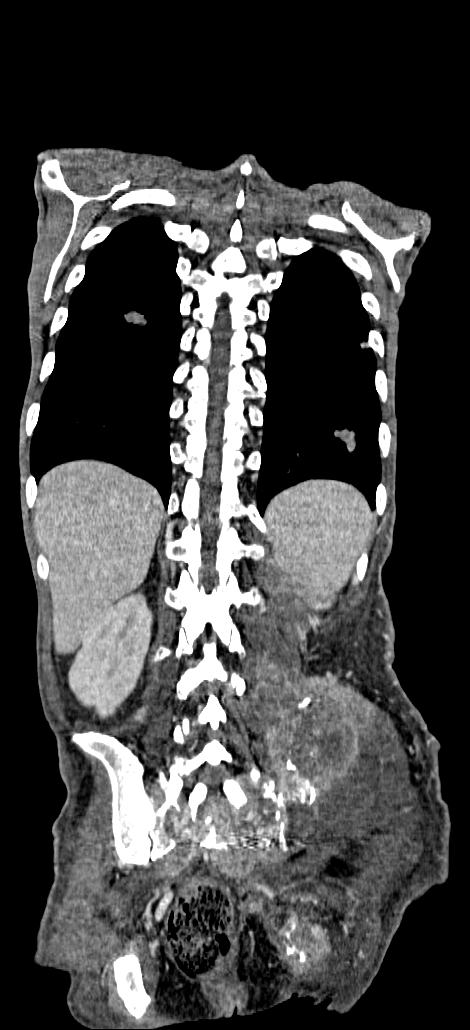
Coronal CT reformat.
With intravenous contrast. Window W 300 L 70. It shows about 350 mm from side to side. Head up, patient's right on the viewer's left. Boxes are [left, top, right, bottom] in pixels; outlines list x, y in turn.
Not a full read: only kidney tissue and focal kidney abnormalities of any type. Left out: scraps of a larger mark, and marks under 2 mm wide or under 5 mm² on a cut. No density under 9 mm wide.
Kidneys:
Right kidney [67, 593, 154, 716]. No left kidney on this image.
No focal abnormality is marked in the right kidney on this image.